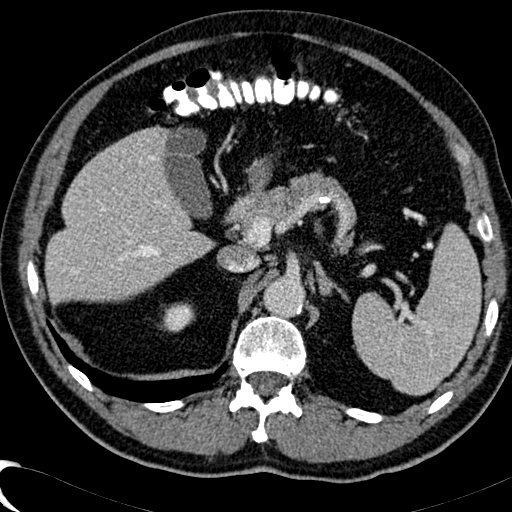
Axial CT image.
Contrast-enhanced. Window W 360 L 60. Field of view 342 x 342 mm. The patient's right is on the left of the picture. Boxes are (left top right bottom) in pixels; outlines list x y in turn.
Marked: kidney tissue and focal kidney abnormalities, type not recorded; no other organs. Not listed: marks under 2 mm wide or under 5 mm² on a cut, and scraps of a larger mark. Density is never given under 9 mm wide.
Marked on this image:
The right renal parenchyma is at (160 302 197 333), at the level of its upper pole. The left kidney is not seen on this cut.
The right kidney shows no marked abnormality here.